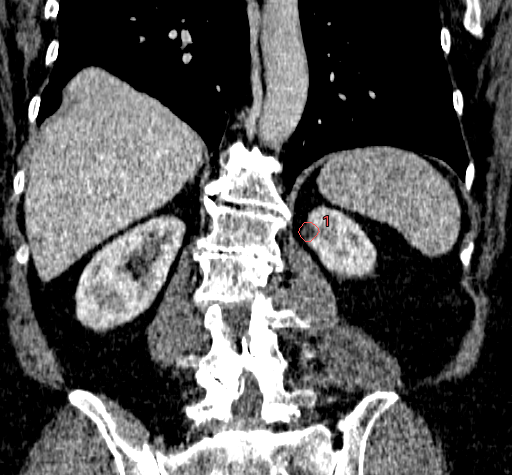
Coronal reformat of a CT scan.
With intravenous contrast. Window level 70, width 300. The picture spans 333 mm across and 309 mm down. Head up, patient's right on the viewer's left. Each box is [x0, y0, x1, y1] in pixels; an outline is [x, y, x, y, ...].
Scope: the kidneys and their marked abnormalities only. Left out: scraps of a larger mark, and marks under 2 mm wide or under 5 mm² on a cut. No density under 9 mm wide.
Right kidney [75, 212, 187, 332]. Left kidney tissue: [307, 203, 379, 279].
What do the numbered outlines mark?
1. Abnormality of the left kidney, medial part, 11 by 10 mm, mean about -5 HU, lower than the kidney tissue beside it (about 125 HU).